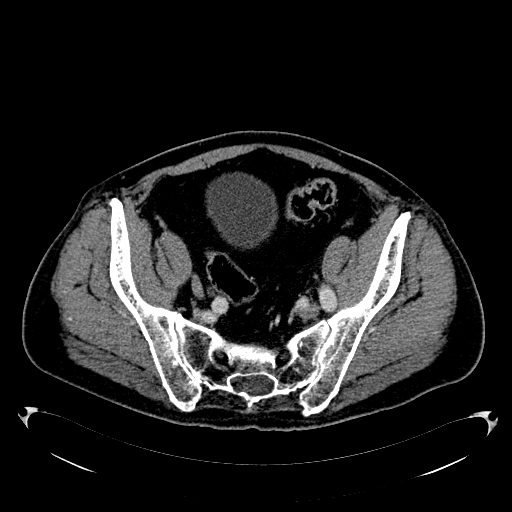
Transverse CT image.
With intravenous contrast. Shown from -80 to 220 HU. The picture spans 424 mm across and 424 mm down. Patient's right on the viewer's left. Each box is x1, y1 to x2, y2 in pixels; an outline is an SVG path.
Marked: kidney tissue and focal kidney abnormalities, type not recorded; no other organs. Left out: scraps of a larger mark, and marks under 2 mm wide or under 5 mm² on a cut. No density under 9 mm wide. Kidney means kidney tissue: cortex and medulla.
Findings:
This slice is roughly 10 cm below the level of the kidney and shows no kidney.